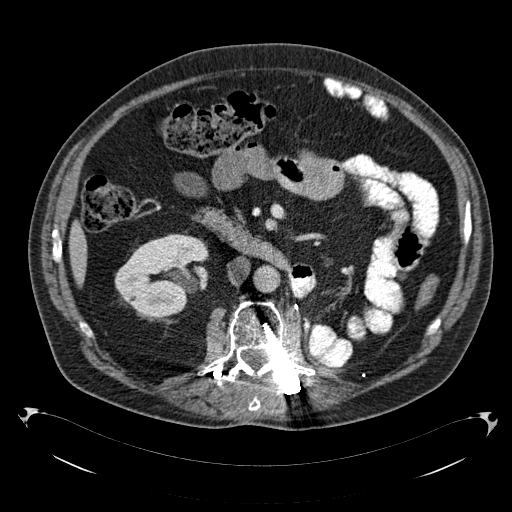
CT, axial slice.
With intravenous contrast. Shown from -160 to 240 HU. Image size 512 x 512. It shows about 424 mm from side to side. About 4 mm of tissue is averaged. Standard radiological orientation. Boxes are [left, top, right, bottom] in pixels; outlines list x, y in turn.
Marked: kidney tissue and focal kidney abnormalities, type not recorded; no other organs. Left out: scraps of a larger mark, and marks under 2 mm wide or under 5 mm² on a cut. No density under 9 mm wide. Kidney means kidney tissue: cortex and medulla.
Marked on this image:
Right kidney [113, 233, 209, 318], at the level of its middle third. There is no left kidney.
6 mm focal abnormality of the right kidney, posterolateral part, at [129, 295, 138, 302].